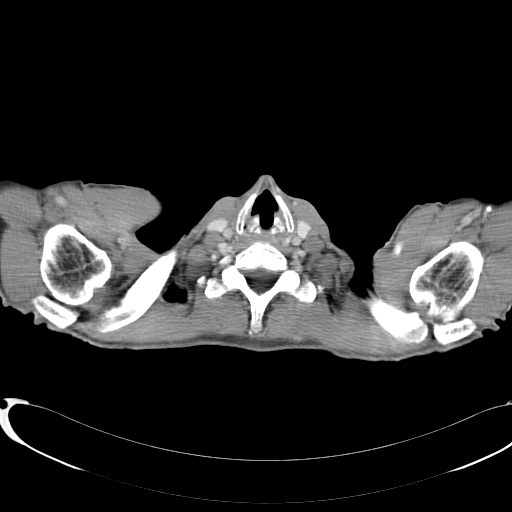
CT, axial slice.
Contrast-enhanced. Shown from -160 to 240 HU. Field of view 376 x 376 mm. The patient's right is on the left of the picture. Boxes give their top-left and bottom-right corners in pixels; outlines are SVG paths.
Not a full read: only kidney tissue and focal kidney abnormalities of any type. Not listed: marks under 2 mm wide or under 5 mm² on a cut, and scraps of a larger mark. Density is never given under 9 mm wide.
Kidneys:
This slice is roughly 28 cm above the level of the kidneys and shows no kidney.